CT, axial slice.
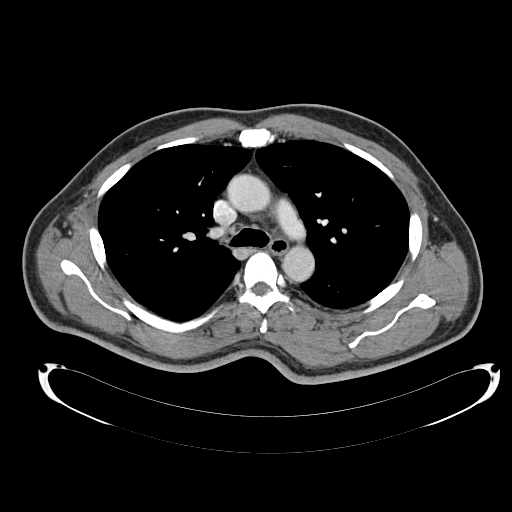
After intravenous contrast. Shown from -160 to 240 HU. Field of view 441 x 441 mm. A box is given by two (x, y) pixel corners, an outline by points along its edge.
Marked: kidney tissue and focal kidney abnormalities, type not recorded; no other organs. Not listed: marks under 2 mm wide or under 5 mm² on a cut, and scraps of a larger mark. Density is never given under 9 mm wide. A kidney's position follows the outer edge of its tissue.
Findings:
The slice lies above the level of the kidneys, by about 16 cm; no kidney tissue is cut.